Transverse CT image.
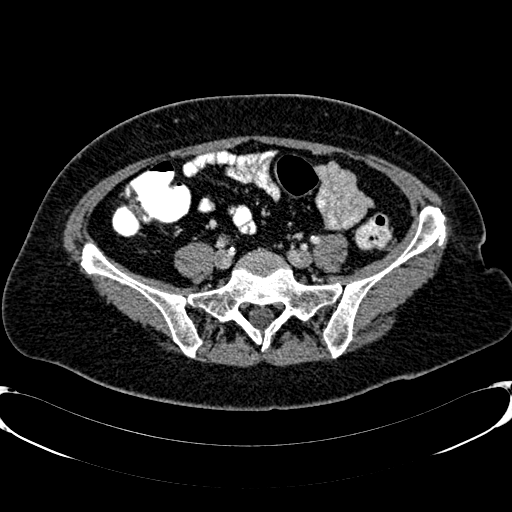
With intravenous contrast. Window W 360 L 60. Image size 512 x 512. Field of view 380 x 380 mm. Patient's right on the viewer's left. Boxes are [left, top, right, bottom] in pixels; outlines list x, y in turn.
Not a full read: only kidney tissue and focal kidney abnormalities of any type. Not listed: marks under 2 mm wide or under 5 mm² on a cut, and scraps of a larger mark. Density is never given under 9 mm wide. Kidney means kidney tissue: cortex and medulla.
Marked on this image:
No kidney is on this slice, which lies about 4 cm below the level of the kidney.